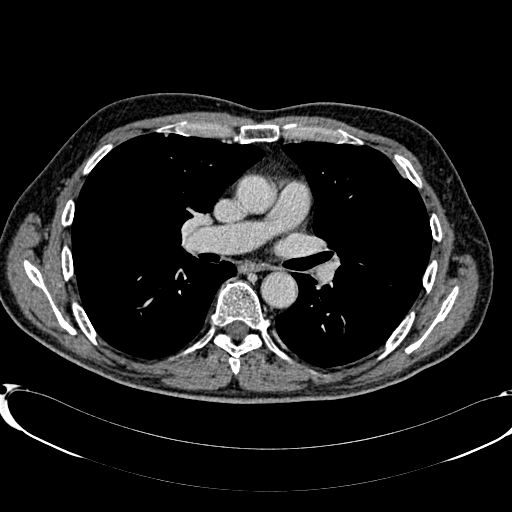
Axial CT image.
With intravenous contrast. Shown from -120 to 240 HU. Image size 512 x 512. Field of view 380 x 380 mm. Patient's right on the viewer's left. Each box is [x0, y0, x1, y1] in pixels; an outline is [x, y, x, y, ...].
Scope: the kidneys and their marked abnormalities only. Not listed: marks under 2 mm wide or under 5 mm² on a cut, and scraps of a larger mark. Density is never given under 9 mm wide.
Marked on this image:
No kidney is on this slice, which lies roughly 19 cm above the level of the kidney.